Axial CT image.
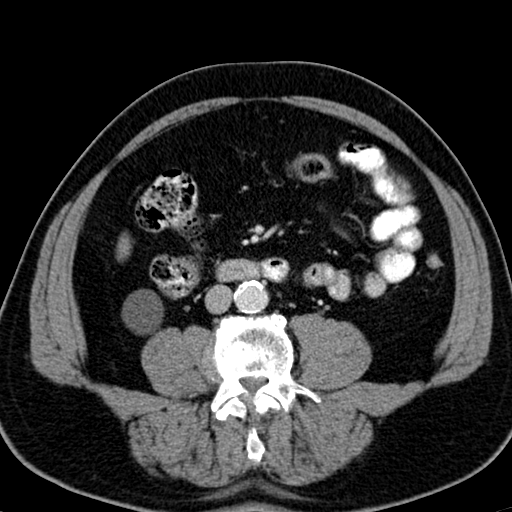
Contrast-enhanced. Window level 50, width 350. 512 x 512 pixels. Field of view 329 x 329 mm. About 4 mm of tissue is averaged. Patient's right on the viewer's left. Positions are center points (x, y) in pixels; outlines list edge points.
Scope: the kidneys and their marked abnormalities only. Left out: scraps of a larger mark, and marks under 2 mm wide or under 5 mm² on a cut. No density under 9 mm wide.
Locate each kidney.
No right kidney tissue is outlined on this cut, only the focal lesion. The left kidney is not seen on this cut.
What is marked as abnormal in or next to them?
Focal lesion of the right kidney, 29 x 27 mm, at center (143, 312); mean about 10 HU, close to water in density.